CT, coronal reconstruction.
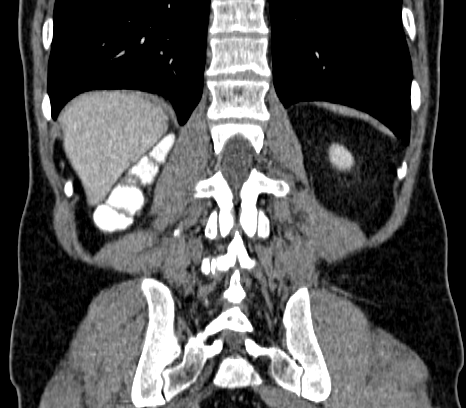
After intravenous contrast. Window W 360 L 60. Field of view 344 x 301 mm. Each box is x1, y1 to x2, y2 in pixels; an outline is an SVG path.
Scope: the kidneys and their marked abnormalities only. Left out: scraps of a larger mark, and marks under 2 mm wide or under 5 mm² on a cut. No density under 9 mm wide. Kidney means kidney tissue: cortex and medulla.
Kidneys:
No right kidney on this image. Left kidney tissue: x1=327 y1=144 x2=356 y2=172.
The left kidney shows no marked abnormality here.